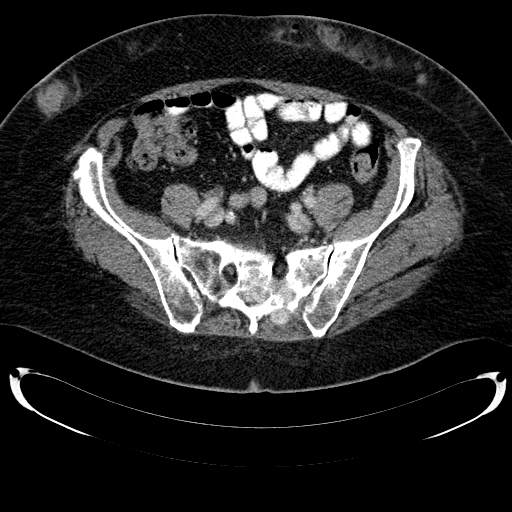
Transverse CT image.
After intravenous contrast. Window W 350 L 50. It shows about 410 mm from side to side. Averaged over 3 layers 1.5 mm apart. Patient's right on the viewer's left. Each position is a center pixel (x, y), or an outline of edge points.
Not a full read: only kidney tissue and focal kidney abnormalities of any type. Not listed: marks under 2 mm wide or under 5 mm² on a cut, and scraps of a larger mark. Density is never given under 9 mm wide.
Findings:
The slice lies below the level of the kidney, by about 6 cm; no kidney tissue is cut.